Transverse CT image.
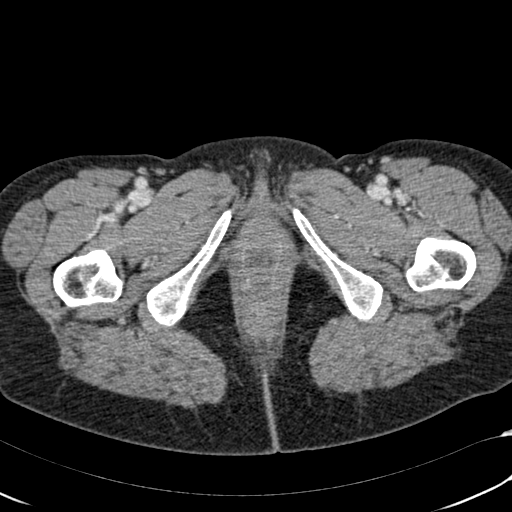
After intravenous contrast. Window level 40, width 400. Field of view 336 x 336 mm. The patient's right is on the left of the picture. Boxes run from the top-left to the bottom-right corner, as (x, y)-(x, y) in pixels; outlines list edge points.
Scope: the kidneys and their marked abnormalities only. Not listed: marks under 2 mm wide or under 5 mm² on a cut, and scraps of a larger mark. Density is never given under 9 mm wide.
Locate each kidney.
The slice lies below the level of the kidneys, by roughly 21 cm; no kidney tissue is cut.
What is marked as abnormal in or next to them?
None.